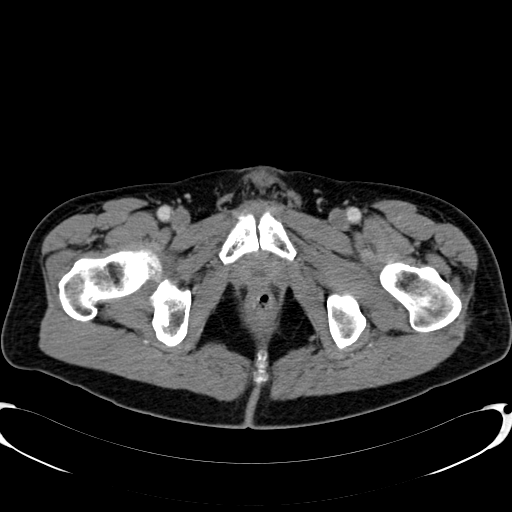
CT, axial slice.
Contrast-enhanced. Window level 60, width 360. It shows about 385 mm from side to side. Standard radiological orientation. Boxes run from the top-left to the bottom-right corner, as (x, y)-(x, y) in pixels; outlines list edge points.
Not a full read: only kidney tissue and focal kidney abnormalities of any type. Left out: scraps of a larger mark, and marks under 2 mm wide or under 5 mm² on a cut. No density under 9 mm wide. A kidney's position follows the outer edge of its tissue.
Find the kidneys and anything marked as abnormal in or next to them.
No kidney is on this slice, which lies roughly 18 cm below the level of the kidneys.